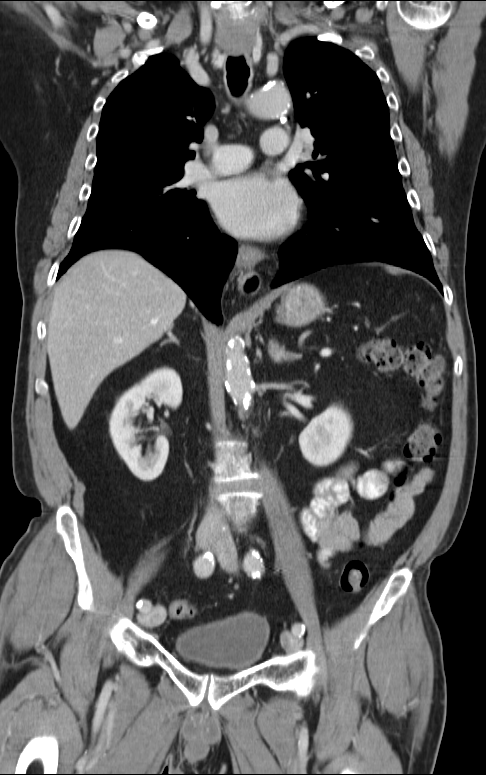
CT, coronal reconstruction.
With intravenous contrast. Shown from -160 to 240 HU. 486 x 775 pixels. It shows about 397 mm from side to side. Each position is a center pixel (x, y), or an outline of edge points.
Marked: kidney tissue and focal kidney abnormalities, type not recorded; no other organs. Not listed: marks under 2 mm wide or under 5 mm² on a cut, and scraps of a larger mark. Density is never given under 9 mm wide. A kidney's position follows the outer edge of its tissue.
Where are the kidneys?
Right kidney tissue: outline (160, 369) (175, 370) (181, 380) (182, 400) (176, 408) (171, 408) (165, 405) (154, 395) (148, 395) (141, 405) (138, 414) (133, 419) (133, 424) (138, 430) (138, 442) (141, 447) (141, 455) (143, 457) (153, 448) (155, 440) (160, 435) (164, 435) (166, 437) (170, 446) (165, 468) (160, 476) (152, 481) (143, 481) (134, 475) (118, 453) (112, 440) (109, 429) (109, 422) (112, 411) (118, 399) (129, 388) (138, 384) (152, 372). Left kidney tissue: outline (330, 406) (341, 406) (350, 416) (352, 424) (351, 437) (348, 441) (344, 452) (334, 463) (324, 467) (317, 467) (311, 464) (304, 457) (299, 445) (299, 436) (302, 430) (314, 417) (322, 413).
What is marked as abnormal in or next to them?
The left kidney shows no marked lesion here.